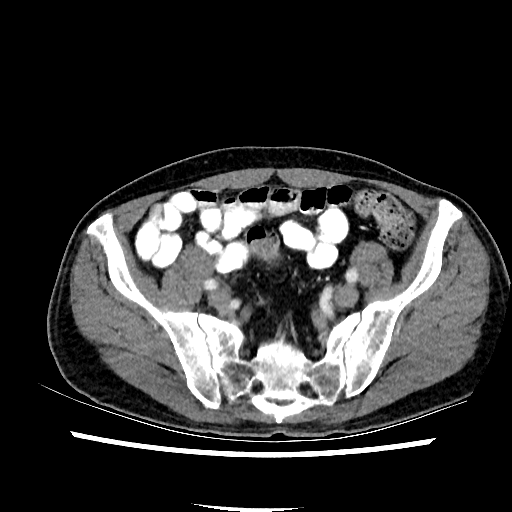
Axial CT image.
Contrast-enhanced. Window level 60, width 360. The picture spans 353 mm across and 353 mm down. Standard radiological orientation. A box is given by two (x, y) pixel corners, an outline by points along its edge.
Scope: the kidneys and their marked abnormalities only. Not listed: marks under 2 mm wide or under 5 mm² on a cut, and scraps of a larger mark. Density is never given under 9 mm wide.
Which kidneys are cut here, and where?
This slice is about 10 cm below the level of the kidneys and shows no kidney.
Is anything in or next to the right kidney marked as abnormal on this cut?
No.
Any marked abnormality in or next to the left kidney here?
No.